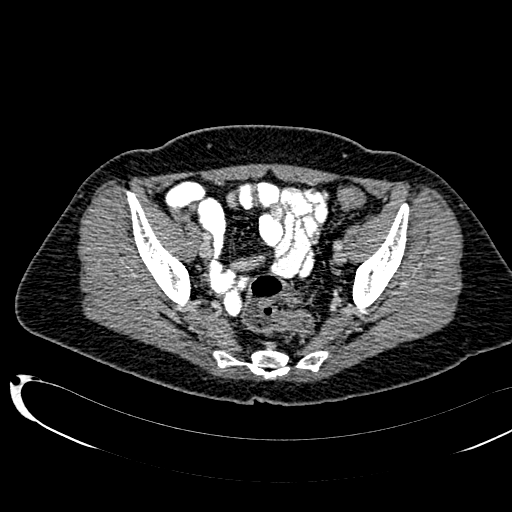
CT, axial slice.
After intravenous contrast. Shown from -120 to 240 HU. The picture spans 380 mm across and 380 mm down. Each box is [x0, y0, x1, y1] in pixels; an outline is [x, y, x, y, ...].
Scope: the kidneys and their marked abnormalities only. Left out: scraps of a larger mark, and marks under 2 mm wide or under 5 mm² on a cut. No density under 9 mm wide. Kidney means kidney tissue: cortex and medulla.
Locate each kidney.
No kidney is on this slice, which lies roughly 11 cm below the level of the kidneys.
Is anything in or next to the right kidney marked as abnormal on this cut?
No.
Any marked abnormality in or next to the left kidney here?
No.